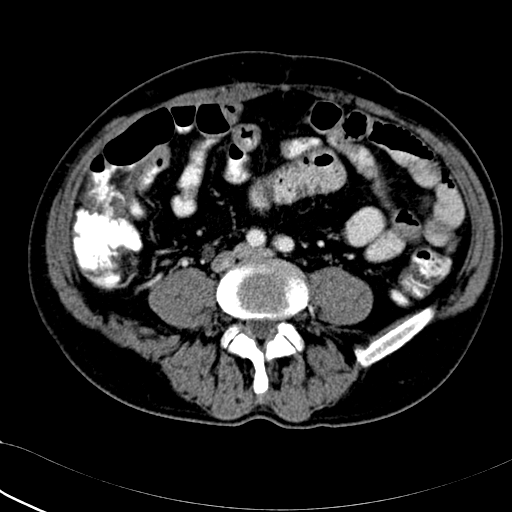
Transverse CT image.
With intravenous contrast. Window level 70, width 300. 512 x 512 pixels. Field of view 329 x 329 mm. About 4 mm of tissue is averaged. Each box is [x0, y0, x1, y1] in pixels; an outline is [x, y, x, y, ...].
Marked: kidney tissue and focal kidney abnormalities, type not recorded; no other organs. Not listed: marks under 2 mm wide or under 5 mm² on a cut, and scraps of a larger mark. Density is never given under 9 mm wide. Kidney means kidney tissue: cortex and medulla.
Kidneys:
The slice lies below the level of the kidney, by roughly 3 cm; no kidney tissue is cut.